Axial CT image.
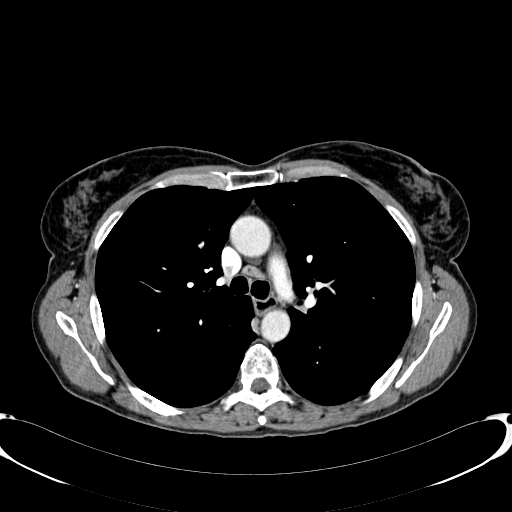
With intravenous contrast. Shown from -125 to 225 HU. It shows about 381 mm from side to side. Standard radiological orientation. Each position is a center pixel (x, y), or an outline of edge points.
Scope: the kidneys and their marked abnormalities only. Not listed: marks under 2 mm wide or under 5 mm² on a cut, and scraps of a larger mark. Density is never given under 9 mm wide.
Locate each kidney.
The slice lies above the level of the kidneys, by roughly 17 cm; no kidney tissue is cut.
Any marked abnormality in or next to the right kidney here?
No.
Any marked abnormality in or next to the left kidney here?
No.